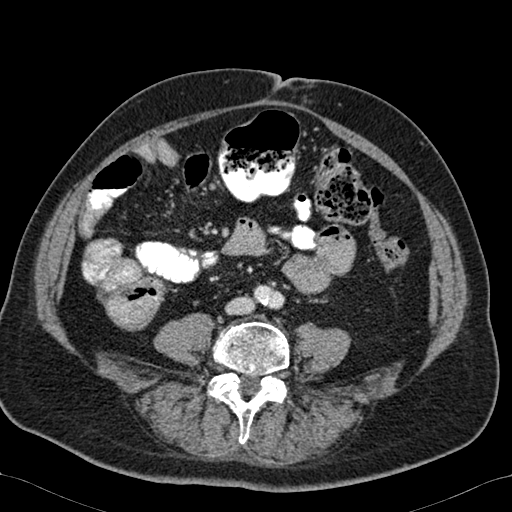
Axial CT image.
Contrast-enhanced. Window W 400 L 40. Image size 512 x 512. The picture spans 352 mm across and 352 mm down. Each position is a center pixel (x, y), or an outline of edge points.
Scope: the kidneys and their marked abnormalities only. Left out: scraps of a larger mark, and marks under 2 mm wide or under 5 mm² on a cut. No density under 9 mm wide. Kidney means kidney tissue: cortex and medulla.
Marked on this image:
The slice lies below the level of the kidney, by less than 3 cm; no kidney tissue is cut.